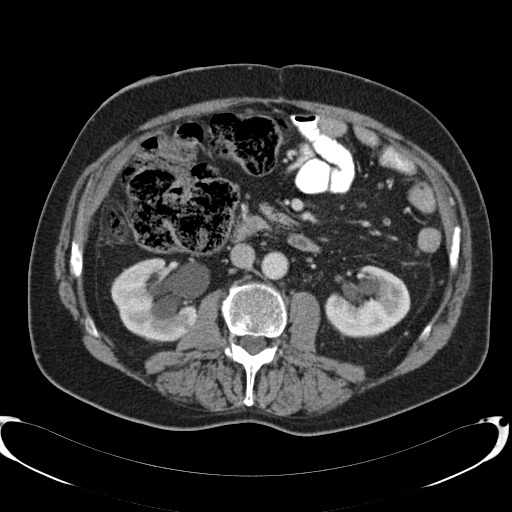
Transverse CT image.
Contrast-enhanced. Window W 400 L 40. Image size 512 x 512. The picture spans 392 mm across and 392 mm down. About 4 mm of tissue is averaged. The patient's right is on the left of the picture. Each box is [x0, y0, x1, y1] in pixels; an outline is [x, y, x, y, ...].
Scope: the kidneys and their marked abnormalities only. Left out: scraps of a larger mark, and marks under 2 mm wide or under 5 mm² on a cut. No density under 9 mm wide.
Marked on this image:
Right kidney tissue: outline [153, 259, 163, 260, 165, 265, 163, 266, 163, 269, 151, 274, 146, 279, 144, 284, 146, 293, 149, 295, 150, 302, 152, 303, 152, 310, 159, 317, 163, 318, 175, 315, 184, 307, 193, 307, 196, 310, 197, 317, 195, 324, 188, 327, 188, 325, 186, 323, 184, 327, 185, 332, 178, 340, 175, 341, 153, 341, 149, 338, 140, 336, 139, 334, 129, 330, 127, 326, 124, 324, 123, 320, 121, 319, 119, 308, 116, 306, 114, 299, 112, 298, 112, 285, 114, 284, 116, 278, 125, 269, 130, 268, 131, 266, 138, 263, 141, 263, 142, 261], cut through its mid portion. Left kidney tissue: outline [363, 266, 376, 266, 377, 268, 383, 269, 386, 272, 391, 273, 394, 276, 400, 278, 405, 283, 406, 288, 409, 291, 410, 308, 409, 312, 406, 314, 404, 319, 399, 321, 396, 325, 394, 325, 392, 328, 386, 330, 383, 333, 376, 334, 375, 336, 364, 337, 347, 336, 346, 334, 341, 333, 330, 323, 325, 306, 327, 305, 327, 300, 333, 294, 342, 296, 348, 302, 356, 307, 362, 306, 364, 303, 369, 302, 370, 300, 376, 300, 379, 298, 379, 287, 375, 285, 374, 282, 365, 274, 360, 273, 360, 269]; the slice crosses its mid portion.
Right renal lesion, at [183, 322, 189, 330]; under 5 mm on this cut. Lesion of the left kidney, at [391, 285, 403, 298]; seen only at its margin on this cut.
Impression: two marked lesions on this image.